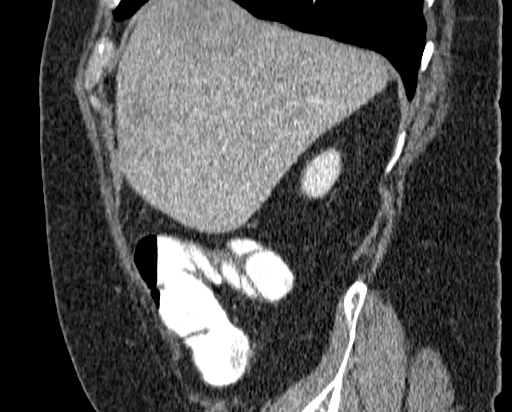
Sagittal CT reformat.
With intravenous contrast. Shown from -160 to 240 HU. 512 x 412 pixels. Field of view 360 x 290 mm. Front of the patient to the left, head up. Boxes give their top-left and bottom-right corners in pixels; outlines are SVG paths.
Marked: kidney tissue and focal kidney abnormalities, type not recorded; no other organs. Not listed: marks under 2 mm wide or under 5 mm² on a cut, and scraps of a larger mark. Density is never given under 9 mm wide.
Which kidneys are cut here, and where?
Right kidney tissue: x1=300 y1=147 x2=342 y2=200.
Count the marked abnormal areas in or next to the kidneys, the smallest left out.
None.
No focal abnormality is recorded in the right kidney on this cut.